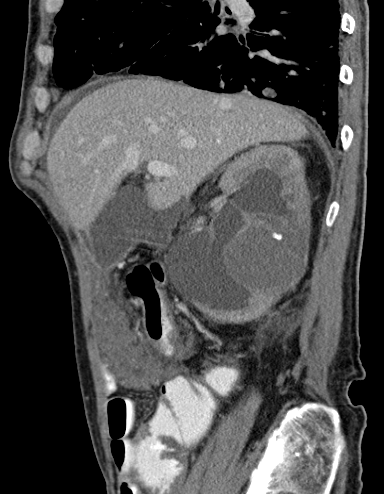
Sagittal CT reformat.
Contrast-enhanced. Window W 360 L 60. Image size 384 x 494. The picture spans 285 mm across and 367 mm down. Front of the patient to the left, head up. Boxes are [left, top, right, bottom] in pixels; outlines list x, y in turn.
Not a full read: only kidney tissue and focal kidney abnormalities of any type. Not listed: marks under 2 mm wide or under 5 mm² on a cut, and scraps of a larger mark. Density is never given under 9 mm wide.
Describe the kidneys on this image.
Right kidney tissue: in two parts, outline [293, 282, 298, 283, 287, 292, 283, 293, 282, 297, 263, 312, 261, 316, 245, 323, 224, 323, 215, 321, 206, 314, 204, 314, 195, 304, 207, 304, 211, 309, 218, 308, 226, 311, 231, 310, 241, 307, 247, 302, 251, 293, 250, 289, 265, 289, 270, 286, 289, 286] and outline [266, 145, 284, 146, 296, 155, 297, 160, 304, 172, 306, 185, 310, 194, 311, 206, 309, 208, 289, 208, 288, 203, 292, 200, 283, 195, 284, 189, 282, 185, 276, 176, 271, 171, 268, 170, 261, 170, 257, 172, 239, 188, 232, 190, 221, 189, 226, 170, 238, 157, 250, 150].
[{"finding": "abnormality", "kidney": "right", "size": "78 x 61 mm", "density": "mean about 30 HU", "location": "outline [294, 207, 309, 207, 311, 208, 312, 216, 306, 230, 309, 246, 305, 256, 307, 266, 304, 275, 297, 282, 294, 282, 290, 286, 272, 286, 264, 290, 250, 289, 245, 285, 240, 284, 234, 280, 224, 264, 222, 248, 227, 240, 239, 229, 243, 219, 245, 217, 255, 215, 284, 212, 287, 209]"}]